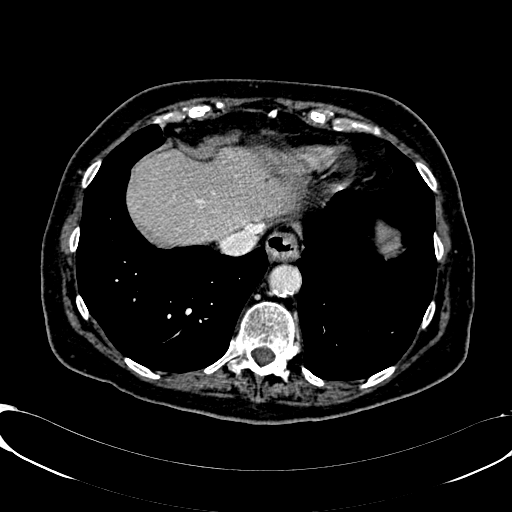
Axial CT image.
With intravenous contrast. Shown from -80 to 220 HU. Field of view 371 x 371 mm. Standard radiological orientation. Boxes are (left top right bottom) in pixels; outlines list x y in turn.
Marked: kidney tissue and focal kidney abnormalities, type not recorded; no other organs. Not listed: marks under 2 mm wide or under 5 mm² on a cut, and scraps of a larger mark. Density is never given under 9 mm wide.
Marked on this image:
The slice lies above the level of the kidneys, by less than 3 cm; no kidney tissue is cut.